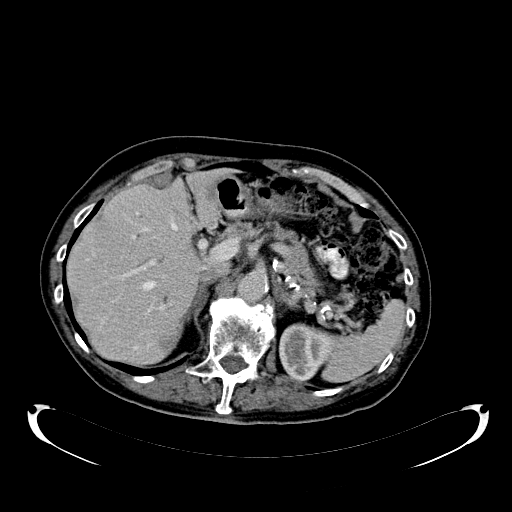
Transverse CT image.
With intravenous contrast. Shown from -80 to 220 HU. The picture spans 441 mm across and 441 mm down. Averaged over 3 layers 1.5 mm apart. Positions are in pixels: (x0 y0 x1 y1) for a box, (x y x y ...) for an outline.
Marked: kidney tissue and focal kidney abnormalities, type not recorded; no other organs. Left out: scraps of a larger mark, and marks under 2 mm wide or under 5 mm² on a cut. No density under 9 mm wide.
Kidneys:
The right kidney is barely touched by this cut. The left renal parenchyma is at (277 322 332 384); the slice crosses its upper pole.
The left kidney shows no marked focal lesion here.